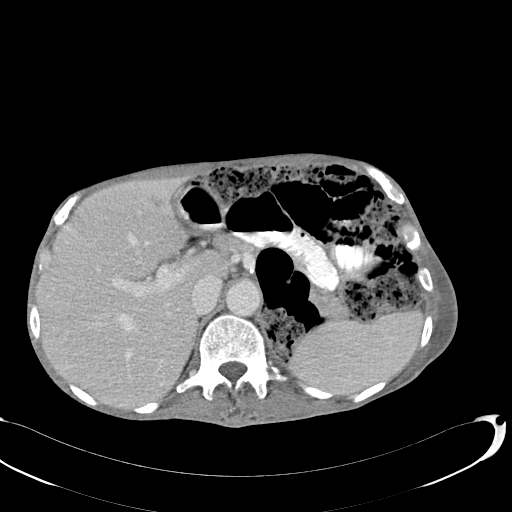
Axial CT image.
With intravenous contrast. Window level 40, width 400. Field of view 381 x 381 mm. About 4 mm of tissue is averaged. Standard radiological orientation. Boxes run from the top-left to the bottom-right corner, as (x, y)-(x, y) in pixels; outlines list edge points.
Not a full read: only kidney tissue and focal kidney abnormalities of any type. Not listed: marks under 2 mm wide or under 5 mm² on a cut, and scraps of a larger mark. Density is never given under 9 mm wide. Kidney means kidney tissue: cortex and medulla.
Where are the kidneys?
No kidney is on this slice, which lies about 3 cm above the level of the kidney.
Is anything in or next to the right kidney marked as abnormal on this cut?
No.
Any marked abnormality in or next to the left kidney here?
No.